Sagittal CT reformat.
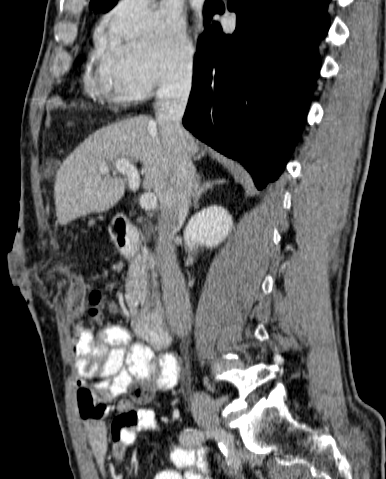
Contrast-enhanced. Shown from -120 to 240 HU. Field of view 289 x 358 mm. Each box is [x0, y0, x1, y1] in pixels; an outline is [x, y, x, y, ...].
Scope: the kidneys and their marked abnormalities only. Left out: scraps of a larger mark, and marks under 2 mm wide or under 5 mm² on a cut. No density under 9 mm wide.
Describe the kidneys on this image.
Right kidney tissue: outline [208, 207, 221, 207, 225, 209, 232, 217, 231, 228, 227, 236, 218, 245, 212, 249, 201, 249, 193, 258, 193, 260, 189, 261, 188, 246, 185, 240, 185, 229, 189, 221, 196, 213].
The right kidney shows no marked abnormality here.